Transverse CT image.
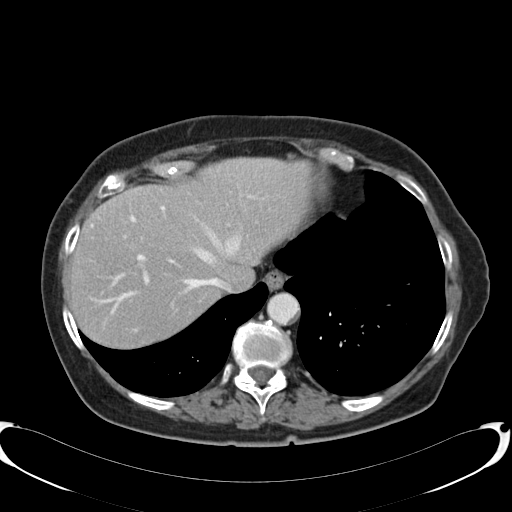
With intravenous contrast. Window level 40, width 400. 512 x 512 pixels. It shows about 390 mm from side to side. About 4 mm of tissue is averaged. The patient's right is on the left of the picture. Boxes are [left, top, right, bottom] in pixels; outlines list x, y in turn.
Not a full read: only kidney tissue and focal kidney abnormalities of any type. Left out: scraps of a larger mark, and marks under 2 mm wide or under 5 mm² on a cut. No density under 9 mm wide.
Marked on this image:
The slice lies above the level of the kidney, by roughly 5 cm; no kidney tissue is cut.